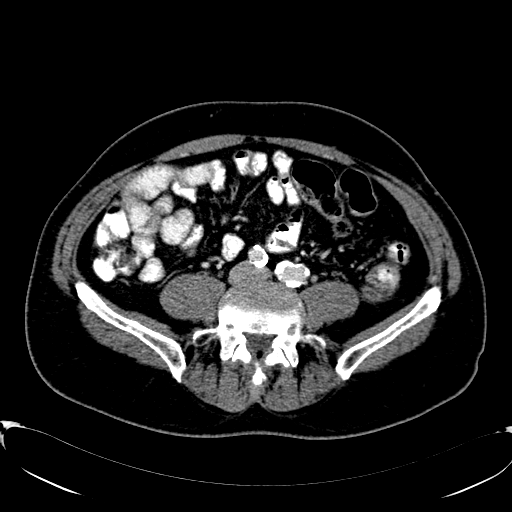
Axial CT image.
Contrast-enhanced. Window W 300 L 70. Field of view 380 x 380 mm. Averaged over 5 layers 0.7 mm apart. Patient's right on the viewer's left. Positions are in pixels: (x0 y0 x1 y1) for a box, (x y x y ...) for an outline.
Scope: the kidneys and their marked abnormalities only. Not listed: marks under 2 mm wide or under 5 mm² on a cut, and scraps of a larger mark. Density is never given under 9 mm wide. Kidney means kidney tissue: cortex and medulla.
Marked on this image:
This slice is about 4 cm below the level of the kidney and shows no kidney.